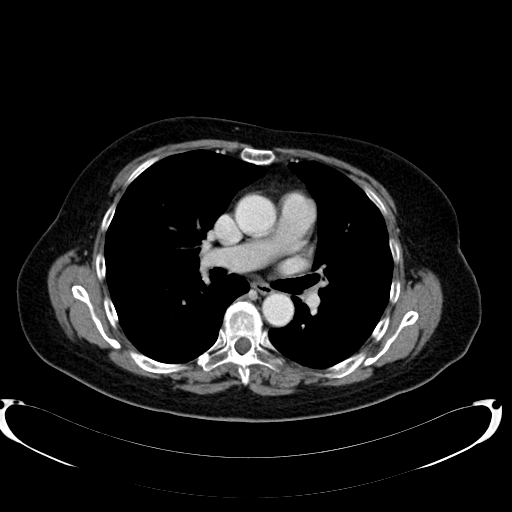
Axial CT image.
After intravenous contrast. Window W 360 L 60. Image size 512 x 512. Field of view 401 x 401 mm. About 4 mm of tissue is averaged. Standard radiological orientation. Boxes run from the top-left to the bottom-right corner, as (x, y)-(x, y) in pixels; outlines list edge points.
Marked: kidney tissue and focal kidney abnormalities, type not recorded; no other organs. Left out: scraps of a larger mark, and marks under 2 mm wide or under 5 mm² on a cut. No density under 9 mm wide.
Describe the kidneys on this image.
This slice is roughly 13 cm above the level of the kidneys and shows no kidney.